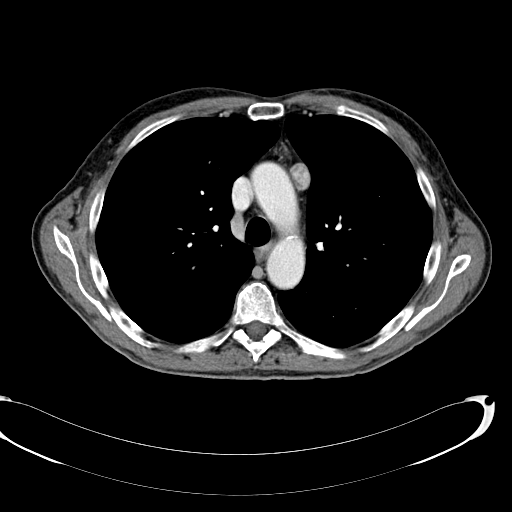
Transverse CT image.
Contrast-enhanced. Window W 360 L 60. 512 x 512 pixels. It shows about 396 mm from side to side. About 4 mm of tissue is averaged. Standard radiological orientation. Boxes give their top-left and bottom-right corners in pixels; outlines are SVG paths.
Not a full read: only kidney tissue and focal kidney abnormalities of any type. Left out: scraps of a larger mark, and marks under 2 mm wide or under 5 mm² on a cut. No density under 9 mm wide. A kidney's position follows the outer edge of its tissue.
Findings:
The slice lies above the level of the kidney, by roughly 17 cm; no kidney tissue is cut.